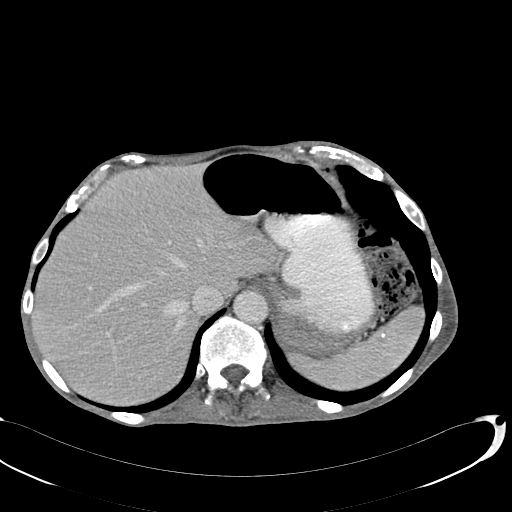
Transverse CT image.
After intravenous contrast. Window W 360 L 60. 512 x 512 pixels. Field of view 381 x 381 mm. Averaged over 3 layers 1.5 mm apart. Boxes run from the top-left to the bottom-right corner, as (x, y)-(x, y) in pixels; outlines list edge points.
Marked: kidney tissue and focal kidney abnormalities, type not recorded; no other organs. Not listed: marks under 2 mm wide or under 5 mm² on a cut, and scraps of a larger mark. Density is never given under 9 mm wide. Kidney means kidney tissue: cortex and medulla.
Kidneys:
The slice lies above the level of the kidney, by roughly 7 cm; no kidney tissue is cut.